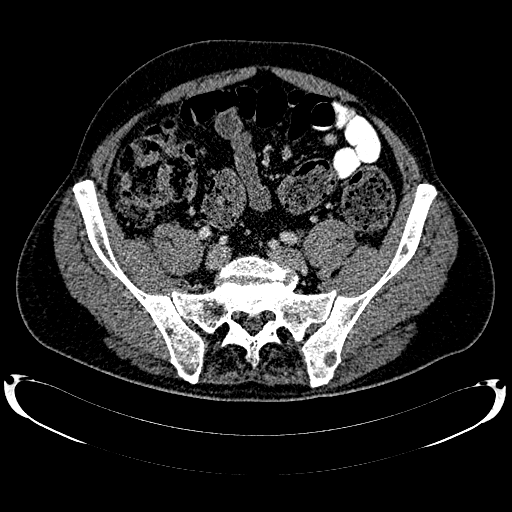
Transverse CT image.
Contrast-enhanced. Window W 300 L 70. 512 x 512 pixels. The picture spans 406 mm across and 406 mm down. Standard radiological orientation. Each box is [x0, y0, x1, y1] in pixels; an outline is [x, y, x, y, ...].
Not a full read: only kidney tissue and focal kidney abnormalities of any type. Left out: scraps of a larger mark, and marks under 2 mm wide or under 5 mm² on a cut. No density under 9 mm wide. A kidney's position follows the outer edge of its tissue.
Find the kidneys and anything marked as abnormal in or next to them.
No kidney is on this slice, which lies about 8 cm below the level of the kidneys.